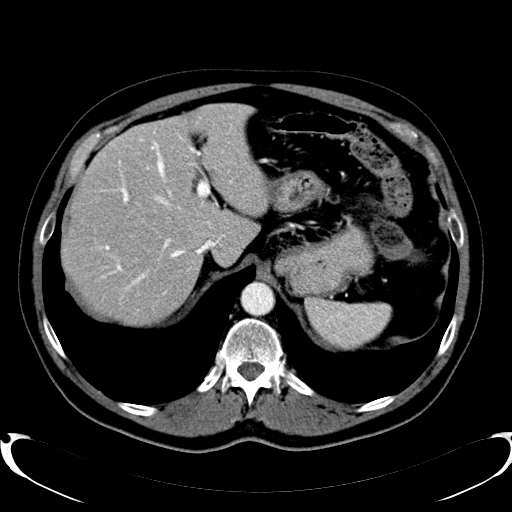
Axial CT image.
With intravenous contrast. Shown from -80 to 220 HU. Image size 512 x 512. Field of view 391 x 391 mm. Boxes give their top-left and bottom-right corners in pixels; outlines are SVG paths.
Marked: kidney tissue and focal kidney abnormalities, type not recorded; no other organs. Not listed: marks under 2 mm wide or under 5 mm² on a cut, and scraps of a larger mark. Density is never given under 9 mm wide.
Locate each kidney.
The slice lies above the level of the kidney, by about 4 cm; no kidney tissue is cut.
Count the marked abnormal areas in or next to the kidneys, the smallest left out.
None.